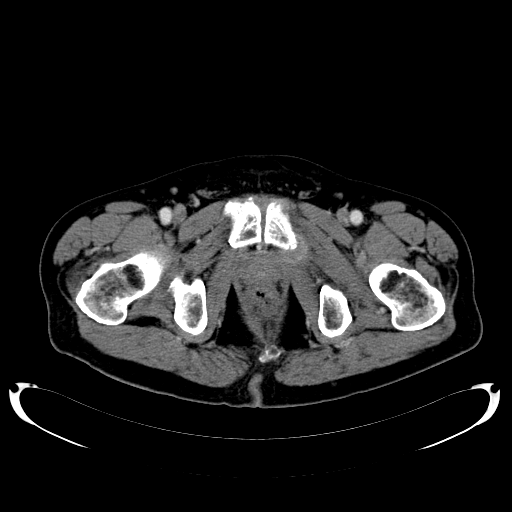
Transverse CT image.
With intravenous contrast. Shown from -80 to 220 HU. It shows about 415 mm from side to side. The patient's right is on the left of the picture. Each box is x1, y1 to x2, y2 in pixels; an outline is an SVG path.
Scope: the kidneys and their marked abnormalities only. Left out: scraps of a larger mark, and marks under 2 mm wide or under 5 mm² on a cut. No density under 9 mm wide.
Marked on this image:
This slice is about 21 cm below the level of the kidneys and shows no kidney.